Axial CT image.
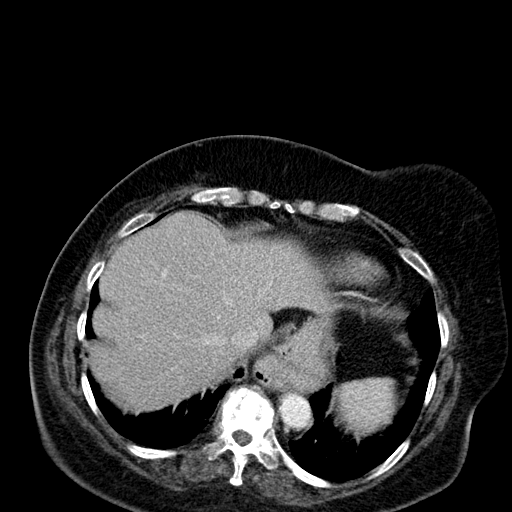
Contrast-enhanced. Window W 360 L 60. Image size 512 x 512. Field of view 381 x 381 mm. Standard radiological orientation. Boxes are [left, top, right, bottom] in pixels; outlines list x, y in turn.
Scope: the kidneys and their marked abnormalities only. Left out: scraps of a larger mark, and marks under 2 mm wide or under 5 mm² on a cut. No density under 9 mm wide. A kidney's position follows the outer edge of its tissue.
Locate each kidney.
The slice lies above the level of the kidneys, by about 3 cm; no kidney tissue is cut.
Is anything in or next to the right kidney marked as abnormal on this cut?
No.
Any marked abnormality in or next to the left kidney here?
No.